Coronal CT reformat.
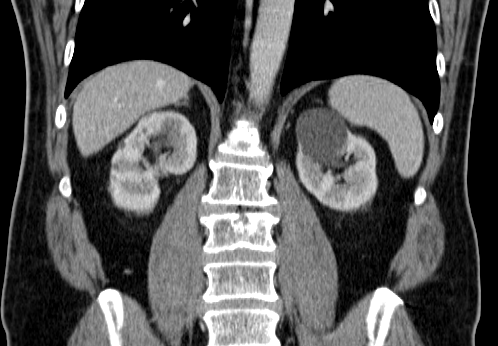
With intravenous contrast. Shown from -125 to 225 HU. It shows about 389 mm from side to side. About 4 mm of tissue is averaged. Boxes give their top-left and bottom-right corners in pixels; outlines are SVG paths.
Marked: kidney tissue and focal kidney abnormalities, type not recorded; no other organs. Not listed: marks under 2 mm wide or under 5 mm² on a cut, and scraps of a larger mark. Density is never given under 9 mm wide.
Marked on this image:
Right kidney tissue: outline M155 113H178L180 115H184L193 126L197 139V155L192 168L184 175H174L168 171H162L159 173L157 176L158 197L153 209L149 213L136 214L128 211L121 205L116 203L112 196L111 180L115 179V176L112 175V169H118L120 167L116 163H112V159L118 150H124L126 146L124 141L125 139L140 120L142 118H148Z. Left kidney tissue: outline M347 129L369 144L376 156L377 190L374 197L363 204L356 211L342 212L326 206L306 188L299 177L297 168V152L299 143L302 151L307 156L311 159L322 162V164L325 166L324 170L326 172L329 171L337 180L340 182H343L345 179L346 170L354 159V157L349 154H345L340 157L339 156L340 150L349 139Z.
5 x 4 mm abnormality of the right kidney, lateral part, at x1=109 y1=174 x2=117 y2=182.
Abnormality of the right kidney, lateral middle third, 6 x 5 mm, at x1=111 y1=162 x2=121 y2=170.
The right kidney has an abnormality of 8 x 6 mm, lateral middle third, at x1=117 y1=139 x2=127 y2=152.
The right kidney has an abnormality of 9 x 6 mm, at x1=143 y1=110 x2=156 y2=120.
Abnormality of the right kidney, at x1=159 y1=120 x2=175 y2=135; seen only at its margin on this cut.
48 x 41 mm abnormality of the left kidney, medial upper third, outline M312 107H325L333 109L336 114L345 122L349 140L340 151L338 163L324 164L321 162L314 161L302 153V148L296 134L297 120L301 113Z; average density 5 HU, near water density, darker than the nearby kidney tissue (about 80 HU).
Left renal abnormality, at x1=359 y1=201 x2=372 y2=211; seen only at its margin on this cut.